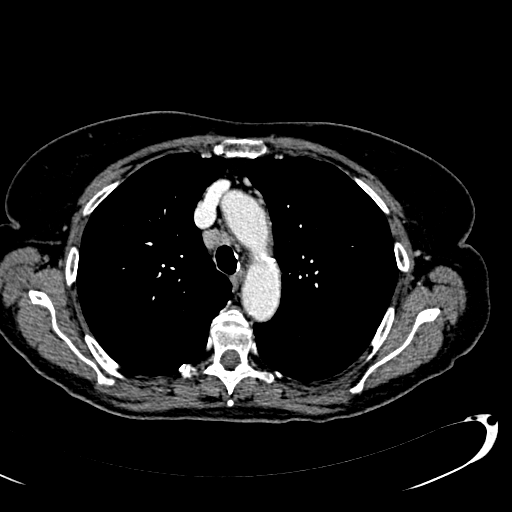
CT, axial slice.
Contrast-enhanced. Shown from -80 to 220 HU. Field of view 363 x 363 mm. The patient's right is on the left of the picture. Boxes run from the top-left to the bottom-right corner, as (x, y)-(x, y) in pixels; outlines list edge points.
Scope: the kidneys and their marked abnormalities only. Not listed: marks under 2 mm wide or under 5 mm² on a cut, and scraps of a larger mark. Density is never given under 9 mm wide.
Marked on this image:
This slice is roughly 19 cm above the level of the kidneys and shows no kidney.